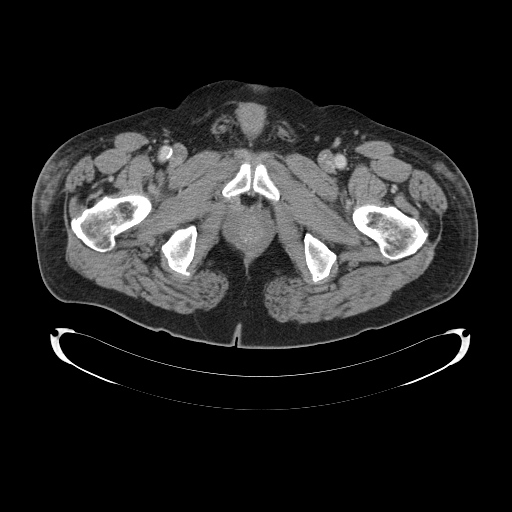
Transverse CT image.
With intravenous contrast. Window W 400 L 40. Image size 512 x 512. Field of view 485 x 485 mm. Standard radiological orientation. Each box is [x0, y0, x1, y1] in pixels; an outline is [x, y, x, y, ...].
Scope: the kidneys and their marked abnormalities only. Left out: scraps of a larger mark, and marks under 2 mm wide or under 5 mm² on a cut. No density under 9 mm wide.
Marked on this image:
No kidney is on this slice, which lies about 19 cm below the level of the kidneys.